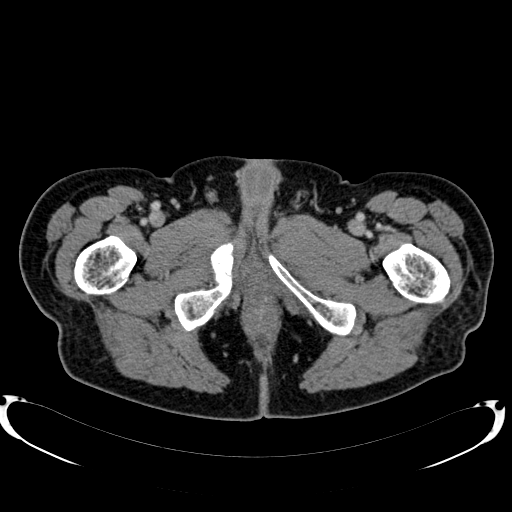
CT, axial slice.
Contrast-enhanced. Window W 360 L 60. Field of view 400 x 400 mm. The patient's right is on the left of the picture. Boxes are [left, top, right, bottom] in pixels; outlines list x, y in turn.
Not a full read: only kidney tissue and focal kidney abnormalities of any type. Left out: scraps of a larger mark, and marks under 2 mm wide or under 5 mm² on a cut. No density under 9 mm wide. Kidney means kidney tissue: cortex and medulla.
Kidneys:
The slice lies below the level of the kidneys, by roughly 22 cm; no kidney tissue is cut.